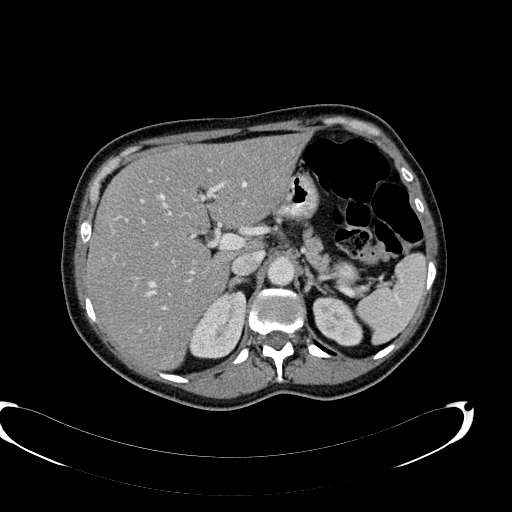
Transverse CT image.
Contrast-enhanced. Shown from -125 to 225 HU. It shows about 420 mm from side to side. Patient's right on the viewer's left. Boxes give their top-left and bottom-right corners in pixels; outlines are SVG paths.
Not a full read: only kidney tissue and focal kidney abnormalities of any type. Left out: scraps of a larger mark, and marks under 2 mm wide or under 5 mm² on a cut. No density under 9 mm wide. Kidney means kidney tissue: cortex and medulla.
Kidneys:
Right kidney tissue: outline M230 293H241L245 296V322L242 328L241 337L230 351V353L220 356L219 358H205L195 356L193 354V351L191 350V338L193 337V333L197 323L205 315L208 307L213 302L224 294Z; the slice crosses its upper third. Left kidney tissue: outline M319 299L338 300L349 308L352 316L354 317L355 321L360 325L362 330V338L360 343L350 346L341 345L336 343L333 339H330L327 336H325L318 329L316 324L315 313L313 312V305Z; the slice crosses its upper third.
No focal abnormality is marked in either kidney on this image.